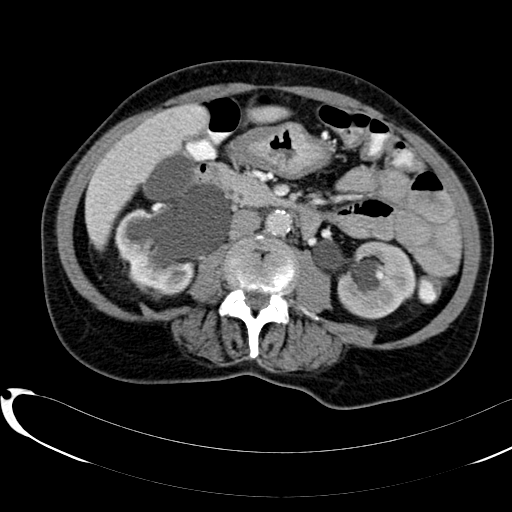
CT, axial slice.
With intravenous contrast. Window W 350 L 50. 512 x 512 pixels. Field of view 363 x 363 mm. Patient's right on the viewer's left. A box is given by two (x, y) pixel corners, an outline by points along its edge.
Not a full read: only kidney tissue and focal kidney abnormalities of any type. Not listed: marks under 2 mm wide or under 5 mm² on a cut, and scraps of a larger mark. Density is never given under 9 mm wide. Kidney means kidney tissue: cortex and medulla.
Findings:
Right kidney tissue: outline (137, 210) (148, 211) (150, 216) (149, 218) (143, 218) (130, 224) (128, 228) (129, 240) (137, 245) (152, 245) (149, 250) (148, 260) (151, 266) (160, 272) (164, 272) (178, 264) (192, 264) (194, 267) (193, 279) (184, 291) (176, 295) (165, 294) (159, 291) (151, 290) (149, 288) (138, 286) (131, 280) (130, 263) (126, 261) (121, 255) (116, 239) (116, 231) (122, 220) (130, 213). Left kidney tissue: outline (386, 240) (387, 244) (398, 247) (400, 250) (402, 250) (408, 255) (410, 263) (412, 264) (413, 271) (415, 272) (416, 276) (415, 292) (409, 299) (407, 299) (402, 305) (400, 305) (398, 309) (390, 313) (389, 315) (380, 317) (379, 319) (367, 319) (366, 317) (354, 315) (349, 310) (346, 309) (340, 302) (339, 292) (337, 291) (340, 278) (343, 275) (350, 275) (355, 283) (358, 285) (358, 287) (364, 289) (365, 291) (366, 291) (367, 289) (376, 288) (378, 285) (377, 276) (381, 277) (385, 272) (384, 263) (377, 257) (374, 257) (373, 255) (369, 255) (368, 257) (363, 257) (361, 260) (357, 260) (355, 258) (355, 252) (361, 245) (366, 244) (370, 241).
No focal abnormality is marked in either kidney on this image.